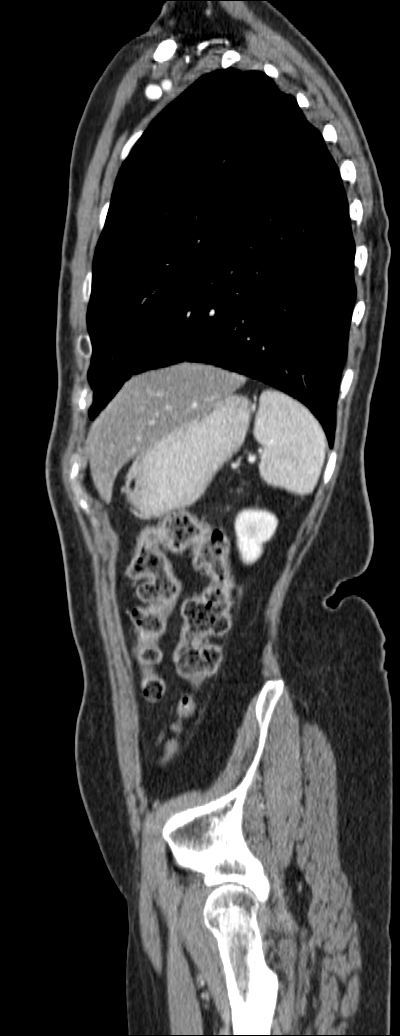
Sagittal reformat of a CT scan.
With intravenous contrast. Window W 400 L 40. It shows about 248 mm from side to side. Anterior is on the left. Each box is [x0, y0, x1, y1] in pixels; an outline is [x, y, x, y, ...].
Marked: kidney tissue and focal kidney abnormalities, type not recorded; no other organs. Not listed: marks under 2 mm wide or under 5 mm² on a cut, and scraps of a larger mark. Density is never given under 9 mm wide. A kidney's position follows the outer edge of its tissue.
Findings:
Left kidney tissue: [233, 508, 279, 565].
No lesion is recorded in the left kidney on this cut.